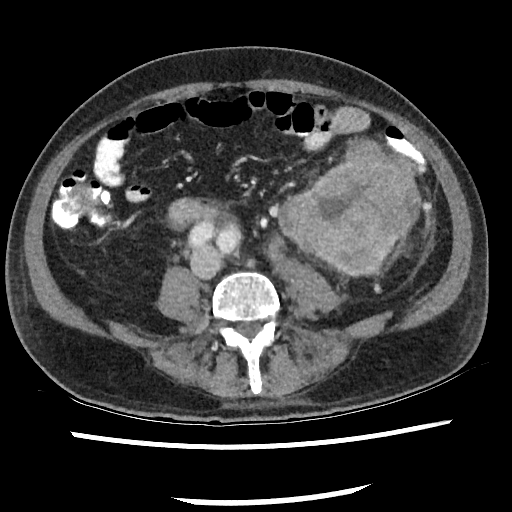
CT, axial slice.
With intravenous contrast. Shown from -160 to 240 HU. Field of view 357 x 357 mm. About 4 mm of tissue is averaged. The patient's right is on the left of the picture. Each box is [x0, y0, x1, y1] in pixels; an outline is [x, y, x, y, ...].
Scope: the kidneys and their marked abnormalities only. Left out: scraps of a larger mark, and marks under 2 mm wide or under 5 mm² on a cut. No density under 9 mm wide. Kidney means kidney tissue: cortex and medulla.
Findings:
The right kidney is not seen on this cut. No left kidney tissue is outlined on this cut, only the focal lesion.
Focal lesion of the left kidney, 100 mm, outline [360, 140, 369, 140, 377, 144, 385, 152, 397, 157, 402, 157, 412, 166, 413, 180, 418, 193, 418, 213, 410, 231, 404, 238, 399, 240, 395, 244, 395, 246, 388, 254, 381, 268, 378, 271, 368, 275, 351, 275, 339, 270, 331, 263, 296, 244, 284, 231, 279, 219, 279, 209, 281, 205, 286, 201, 301, 196, 308, 192, 325, 174, 339, 165, 348, 155, 352, 146]; attenuation near 70 HU.